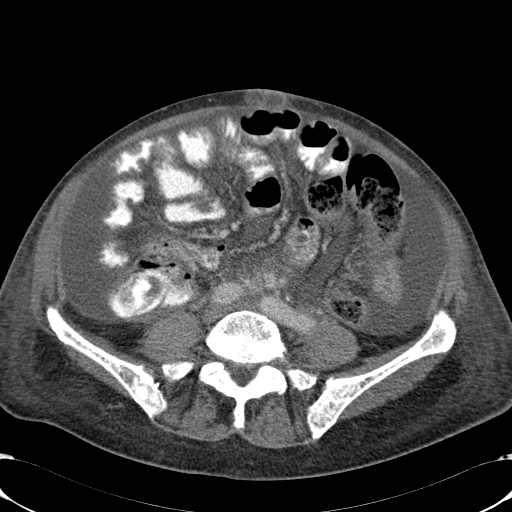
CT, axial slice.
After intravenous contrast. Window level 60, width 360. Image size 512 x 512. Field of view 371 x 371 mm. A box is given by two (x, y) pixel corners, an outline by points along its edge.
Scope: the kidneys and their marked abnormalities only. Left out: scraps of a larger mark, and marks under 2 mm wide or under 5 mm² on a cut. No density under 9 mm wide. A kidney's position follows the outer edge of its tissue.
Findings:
This slice is roughly 3 cm below the level of the kidneys and shows no kidney.